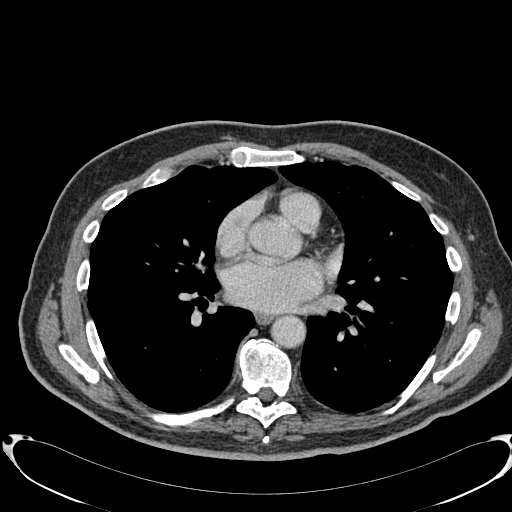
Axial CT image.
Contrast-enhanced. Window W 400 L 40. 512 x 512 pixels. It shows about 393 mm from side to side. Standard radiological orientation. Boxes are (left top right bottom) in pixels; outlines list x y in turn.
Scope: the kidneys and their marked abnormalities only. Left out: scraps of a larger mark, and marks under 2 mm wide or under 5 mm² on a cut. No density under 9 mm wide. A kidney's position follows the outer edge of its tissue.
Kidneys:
The slice lies above the level of the kidneys, by roughly 14 cm; no kidney tissue is cut.